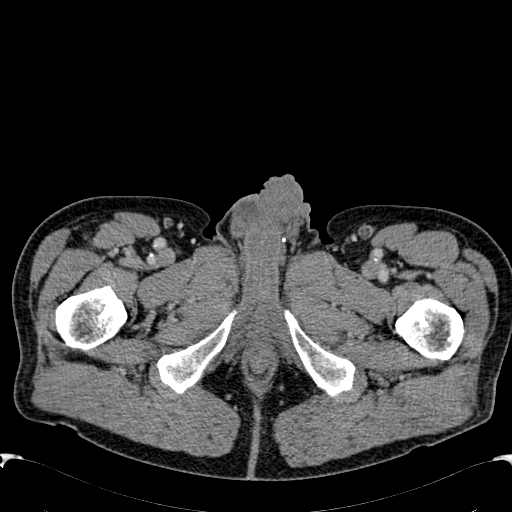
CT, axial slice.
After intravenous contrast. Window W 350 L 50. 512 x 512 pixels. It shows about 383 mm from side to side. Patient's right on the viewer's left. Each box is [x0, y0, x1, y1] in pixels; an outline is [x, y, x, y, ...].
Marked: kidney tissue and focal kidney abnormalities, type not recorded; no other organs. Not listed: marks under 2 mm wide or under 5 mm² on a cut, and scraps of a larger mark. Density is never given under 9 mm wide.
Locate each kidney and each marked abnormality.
This slice is about 23 cm below the level of the kidneys and shows no kidney.